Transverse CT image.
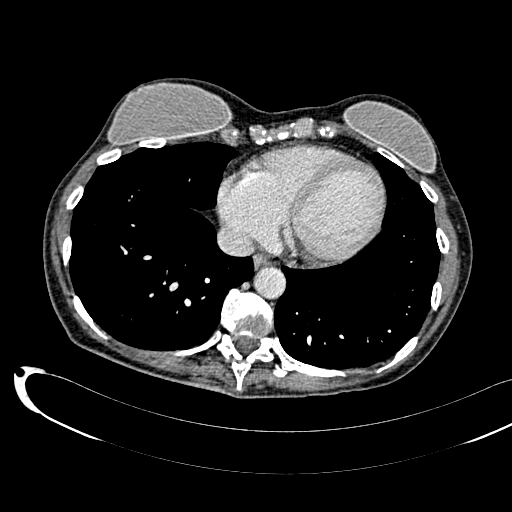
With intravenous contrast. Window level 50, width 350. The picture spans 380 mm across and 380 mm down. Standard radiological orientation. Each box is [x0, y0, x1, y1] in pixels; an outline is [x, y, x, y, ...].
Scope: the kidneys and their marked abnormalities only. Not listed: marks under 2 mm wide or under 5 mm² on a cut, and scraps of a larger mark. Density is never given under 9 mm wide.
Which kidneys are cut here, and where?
No kidney is on this slice, which lies about 4 cm above the level of the kidneys.
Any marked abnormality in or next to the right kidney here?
No.
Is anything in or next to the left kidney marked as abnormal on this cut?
No.